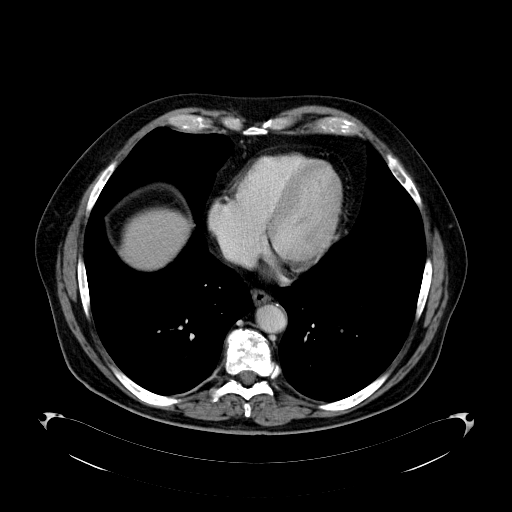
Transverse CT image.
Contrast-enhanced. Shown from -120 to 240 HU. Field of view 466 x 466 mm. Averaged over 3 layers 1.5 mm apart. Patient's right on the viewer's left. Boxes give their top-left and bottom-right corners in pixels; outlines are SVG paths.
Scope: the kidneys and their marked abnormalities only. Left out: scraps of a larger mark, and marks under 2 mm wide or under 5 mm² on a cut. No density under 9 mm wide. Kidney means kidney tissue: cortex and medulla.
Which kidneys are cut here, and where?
This slice is about 12 cm above the level of the kidneys and shows no kidney.
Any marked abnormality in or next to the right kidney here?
No.
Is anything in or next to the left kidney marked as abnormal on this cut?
No.